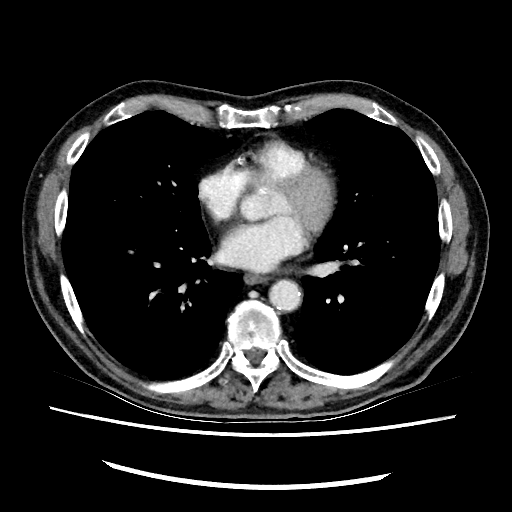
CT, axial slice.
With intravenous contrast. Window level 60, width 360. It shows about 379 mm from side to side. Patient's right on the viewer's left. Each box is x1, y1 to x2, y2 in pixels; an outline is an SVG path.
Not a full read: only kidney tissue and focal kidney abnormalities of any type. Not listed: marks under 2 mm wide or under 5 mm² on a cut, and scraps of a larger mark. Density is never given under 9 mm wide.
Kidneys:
This slice is roughly 11 cm above the level of the kidneys and shows no kidney.